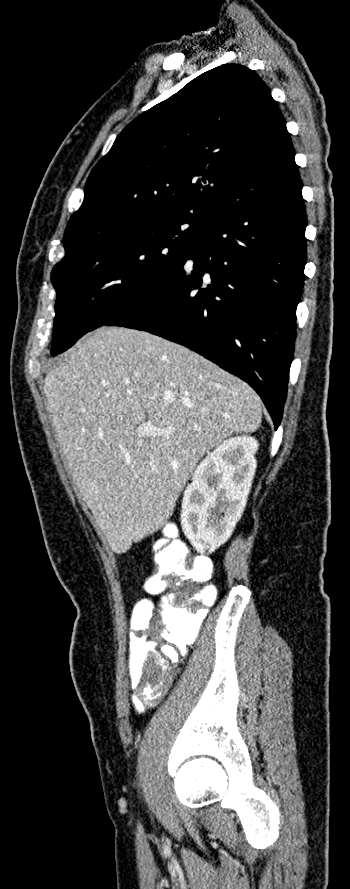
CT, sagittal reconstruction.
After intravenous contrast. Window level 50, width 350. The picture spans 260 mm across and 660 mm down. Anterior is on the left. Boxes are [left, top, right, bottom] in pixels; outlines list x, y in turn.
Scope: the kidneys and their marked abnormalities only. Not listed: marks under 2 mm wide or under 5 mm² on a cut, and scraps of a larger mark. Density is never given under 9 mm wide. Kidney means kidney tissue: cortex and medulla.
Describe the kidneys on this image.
The right renal parenchyma is at [180, 435, 261, 557].
The right kidney shows no marked abnormality here.